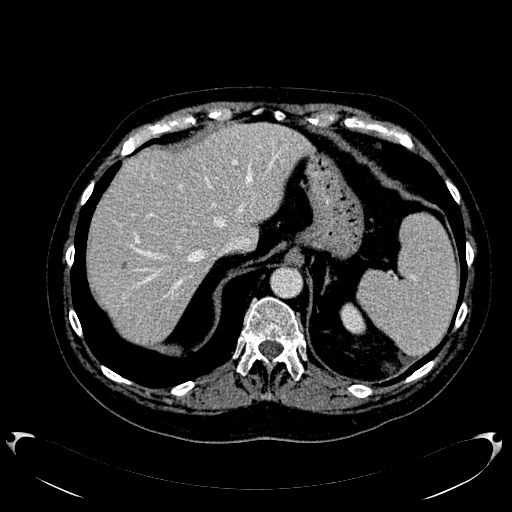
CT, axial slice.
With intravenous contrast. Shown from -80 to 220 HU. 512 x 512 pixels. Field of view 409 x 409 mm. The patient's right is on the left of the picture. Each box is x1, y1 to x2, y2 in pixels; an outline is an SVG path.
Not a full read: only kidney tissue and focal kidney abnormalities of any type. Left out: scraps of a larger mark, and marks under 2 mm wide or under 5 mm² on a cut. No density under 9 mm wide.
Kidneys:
No right kidney on this image. Left kidney x1=338 y1=302 x2=368 y2=336.
The left kidney shows no marked focal abnormality here.